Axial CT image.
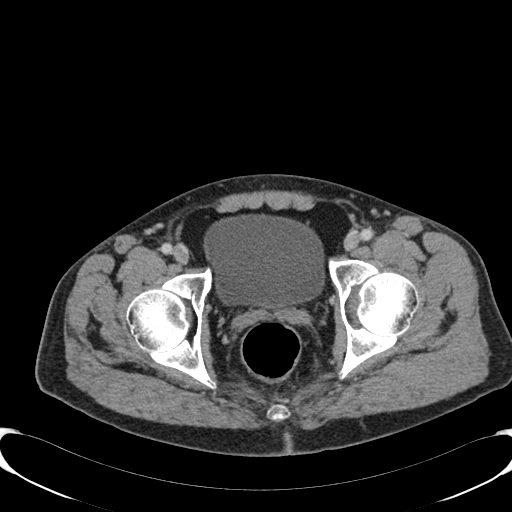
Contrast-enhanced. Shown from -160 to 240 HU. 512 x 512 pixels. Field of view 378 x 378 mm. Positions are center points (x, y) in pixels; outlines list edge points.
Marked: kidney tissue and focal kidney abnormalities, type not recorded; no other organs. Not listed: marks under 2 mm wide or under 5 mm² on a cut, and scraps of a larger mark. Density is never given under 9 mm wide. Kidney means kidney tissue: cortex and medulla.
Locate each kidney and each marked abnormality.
No kidney is on this slice, which lies about 14 cm below the level of the kidney.